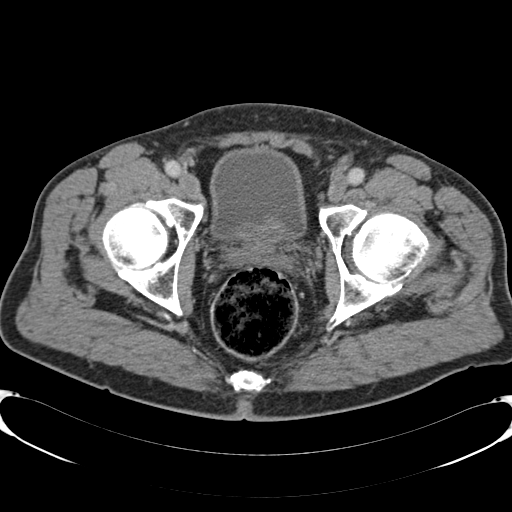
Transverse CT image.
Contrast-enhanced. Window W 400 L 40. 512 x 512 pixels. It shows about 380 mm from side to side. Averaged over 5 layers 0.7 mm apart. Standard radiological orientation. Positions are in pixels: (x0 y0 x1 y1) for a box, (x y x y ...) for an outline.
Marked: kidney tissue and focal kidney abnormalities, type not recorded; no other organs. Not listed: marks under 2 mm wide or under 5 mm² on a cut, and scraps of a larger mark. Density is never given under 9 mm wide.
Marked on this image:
This slice is roughly 16 cm below the level of the kidneys and shows no kidney.